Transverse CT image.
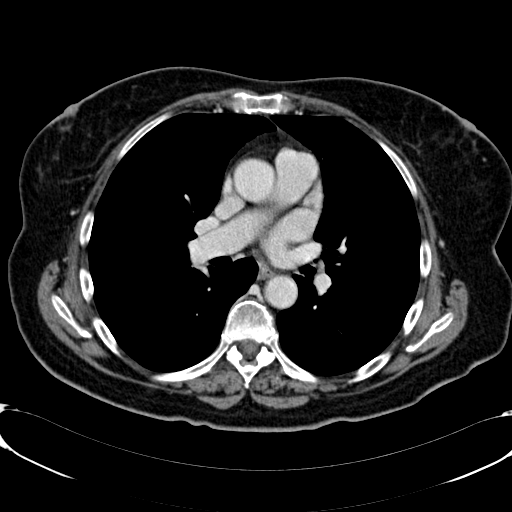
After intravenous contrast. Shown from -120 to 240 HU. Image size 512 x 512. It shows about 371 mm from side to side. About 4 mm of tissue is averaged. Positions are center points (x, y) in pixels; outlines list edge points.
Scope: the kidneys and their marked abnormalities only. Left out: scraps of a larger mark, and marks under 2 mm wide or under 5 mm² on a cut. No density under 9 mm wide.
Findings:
The slice lies above the level of the kidneys, by about 11 cm; no kidney tissue is cut.